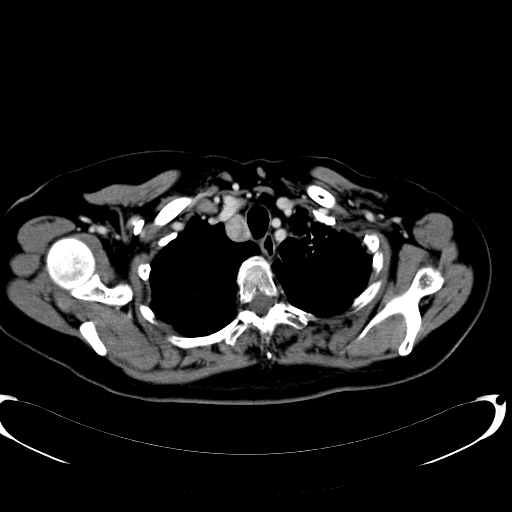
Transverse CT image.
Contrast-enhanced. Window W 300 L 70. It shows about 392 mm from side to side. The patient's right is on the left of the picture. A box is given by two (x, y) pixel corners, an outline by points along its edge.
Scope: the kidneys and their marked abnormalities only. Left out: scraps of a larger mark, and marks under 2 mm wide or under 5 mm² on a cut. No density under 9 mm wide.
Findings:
This slice is roughly 23 cm above the level of the kidneys and shows no kidney.